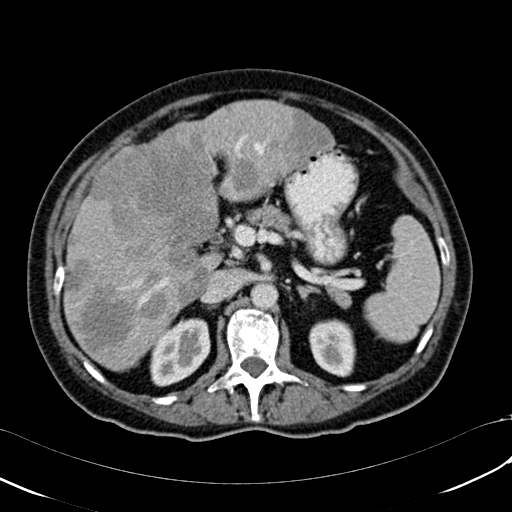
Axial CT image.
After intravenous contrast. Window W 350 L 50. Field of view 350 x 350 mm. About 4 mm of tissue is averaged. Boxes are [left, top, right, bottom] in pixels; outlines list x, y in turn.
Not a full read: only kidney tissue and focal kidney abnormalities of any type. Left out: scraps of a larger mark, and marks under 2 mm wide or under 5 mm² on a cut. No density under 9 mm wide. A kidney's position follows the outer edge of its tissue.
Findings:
The right renal parenchyma is at [148, 317, 212, 388]; the slice crosses its upper third. The left renal parenchyma is at [309, 319, 357, 378], at the level of its upper third.
No focal lesion is recorded in either kidney on this cut.